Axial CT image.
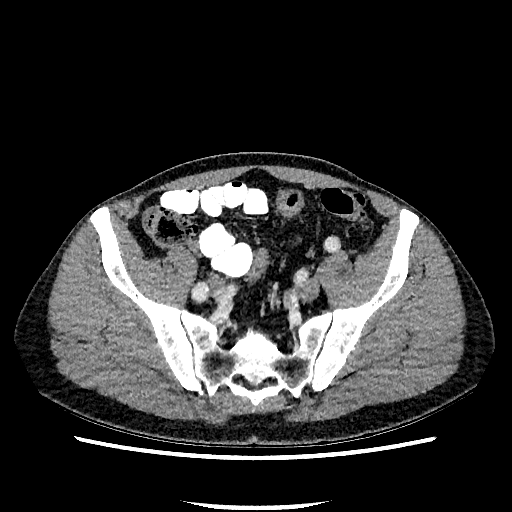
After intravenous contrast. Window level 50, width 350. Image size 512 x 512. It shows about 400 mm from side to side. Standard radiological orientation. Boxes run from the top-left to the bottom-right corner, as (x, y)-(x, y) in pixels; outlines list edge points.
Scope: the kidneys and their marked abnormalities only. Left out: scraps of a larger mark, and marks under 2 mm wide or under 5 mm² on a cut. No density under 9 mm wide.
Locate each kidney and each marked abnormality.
The slice lies below the level of the kidneys, by roughly 12 cm; no kidney tissue is cut.